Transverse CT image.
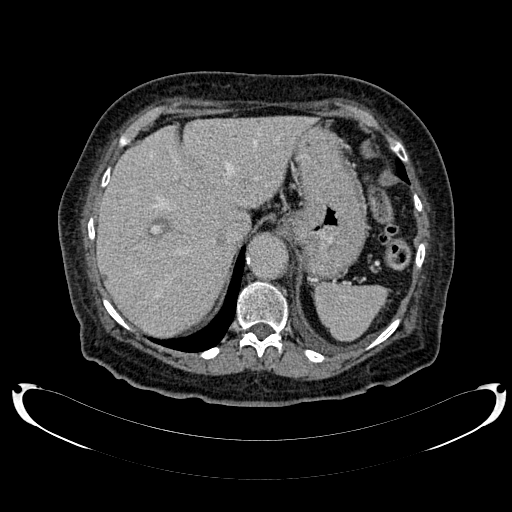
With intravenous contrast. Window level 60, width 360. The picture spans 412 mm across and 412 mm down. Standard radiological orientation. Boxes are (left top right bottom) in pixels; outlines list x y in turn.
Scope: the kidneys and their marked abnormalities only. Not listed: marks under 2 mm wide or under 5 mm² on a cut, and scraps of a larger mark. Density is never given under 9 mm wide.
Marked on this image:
The slice lies above the level of the kidneys, by about 3 cm; no kidney tissue is cut.